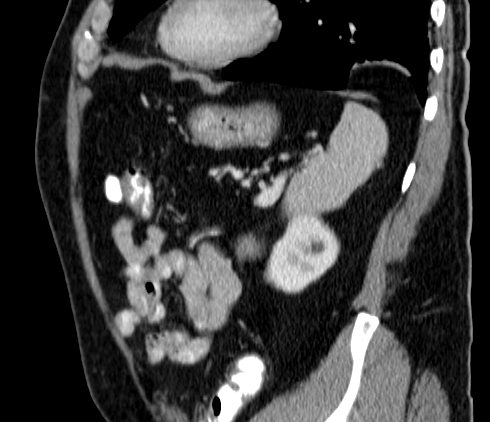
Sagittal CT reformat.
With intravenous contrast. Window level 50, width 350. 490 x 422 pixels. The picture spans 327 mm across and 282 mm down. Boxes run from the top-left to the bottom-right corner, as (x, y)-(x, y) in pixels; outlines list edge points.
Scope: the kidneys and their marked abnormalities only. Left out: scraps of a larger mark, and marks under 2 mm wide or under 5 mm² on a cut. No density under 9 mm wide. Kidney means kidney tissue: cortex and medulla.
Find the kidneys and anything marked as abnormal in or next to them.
Left kidney (264, 211)-(341, 296).
9 by 9 mm abnormality of the left kidney, mid portion, at (310, 240)-(324, 254).